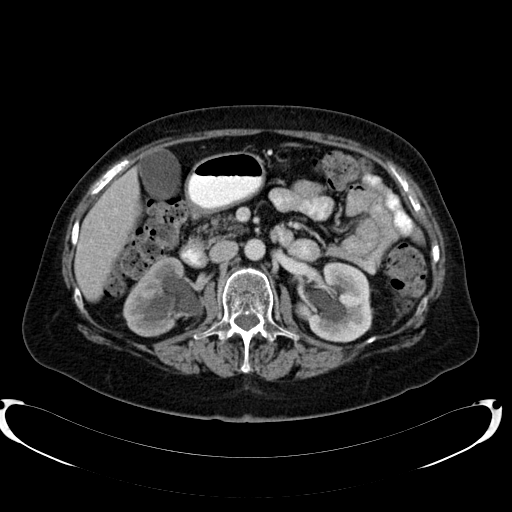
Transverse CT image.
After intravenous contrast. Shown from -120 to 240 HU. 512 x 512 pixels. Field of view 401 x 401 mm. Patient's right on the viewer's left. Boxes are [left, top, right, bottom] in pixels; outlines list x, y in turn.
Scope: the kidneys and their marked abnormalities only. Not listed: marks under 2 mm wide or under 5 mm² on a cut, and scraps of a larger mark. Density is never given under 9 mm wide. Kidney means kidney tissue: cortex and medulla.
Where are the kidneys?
Right kidney tissue: outline [164, 258, 177, 259, 183, 266, 183, 274, 181, 277, 173, 281, 168, 281, 162, 284, 160, 293, 151, 304, 150, 309, 155, 314, 174, 320, 175, 325, 160, 335, 143, 337, 135, 332, 137, 332, 134, 331, 128, 325, 123, 314, 124, 303, 126, 303, 133, 288, 145, 272, 156, 261], cut through its mid portion. Left kidney tissue: outline [329, 263, 349, 264, 350, 266, 359, 269, 369, 282, 370, 307, 372, 308, 373, 318, 372, 326, 363, 336, 357, 338, 354, 341, 337, 342, 324, 340, 323, 338, 315, 335, 312, 329, 310, 328, 308, 321, 301, 317, 297, 312, 297, 306, 304, 304, 310, 310, 311, 313, 318, 314, 321, 317, 329, 319, 336, 319, 345, 314, 345, 307, 341, 304, 340, 301, 340, 296, 343, 290, 342, 288, 339, 286, 329, 285, 326, 279, 324, 278, 324, 267], at the level of its mid portion.
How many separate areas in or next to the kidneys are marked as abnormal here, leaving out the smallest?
None.
No focal abnormality is marked in either kidney on this image.